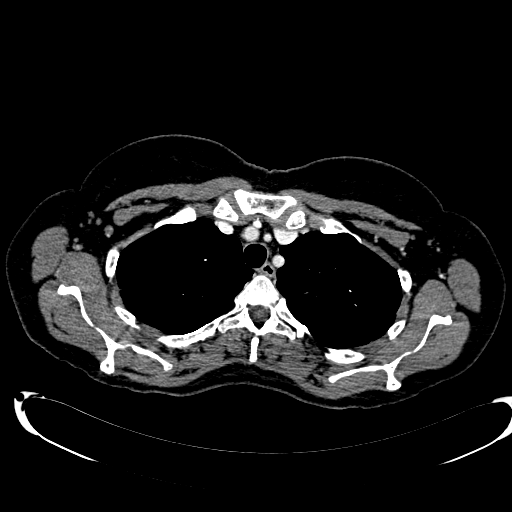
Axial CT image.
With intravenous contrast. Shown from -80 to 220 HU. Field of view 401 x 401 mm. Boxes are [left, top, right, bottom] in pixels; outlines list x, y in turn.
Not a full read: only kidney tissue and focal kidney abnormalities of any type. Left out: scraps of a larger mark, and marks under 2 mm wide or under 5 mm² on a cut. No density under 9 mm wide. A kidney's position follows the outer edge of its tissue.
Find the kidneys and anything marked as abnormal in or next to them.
No kidney is on this slice, which lies about 23 cm above the level of the kidneys.